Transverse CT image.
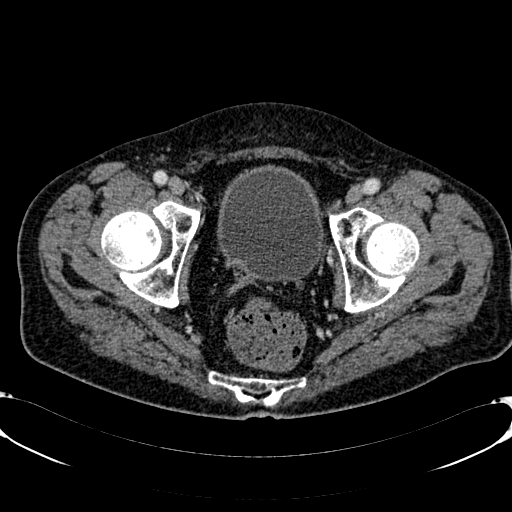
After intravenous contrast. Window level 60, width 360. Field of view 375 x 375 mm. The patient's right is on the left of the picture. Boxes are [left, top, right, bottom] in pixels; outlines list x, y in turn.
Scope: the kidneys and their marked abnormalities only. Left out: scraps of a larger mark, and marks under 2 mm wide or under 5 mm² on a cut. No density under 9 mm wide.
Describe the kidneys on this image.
This slice is roughly 16 cm below the level of the kidneys and shows no kidney.